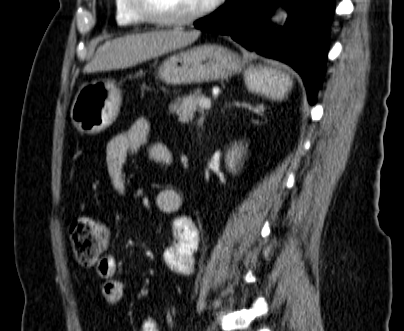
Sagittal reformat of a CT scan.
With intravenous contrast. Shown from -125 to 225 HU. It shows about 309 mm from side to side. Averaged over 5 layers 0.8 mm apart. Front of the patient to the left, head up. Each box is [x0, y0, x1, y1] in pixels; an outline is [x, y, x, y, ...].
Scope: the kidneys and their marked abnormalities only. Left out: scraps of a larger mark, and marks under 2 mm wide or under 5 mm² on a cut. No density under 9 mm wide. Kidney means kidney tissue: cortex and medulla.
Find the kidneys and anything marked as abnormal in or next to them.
The left renal parenchyma is at [224, 145, 244, 173].
No focal abnormality is marked in the left kidney on this image.